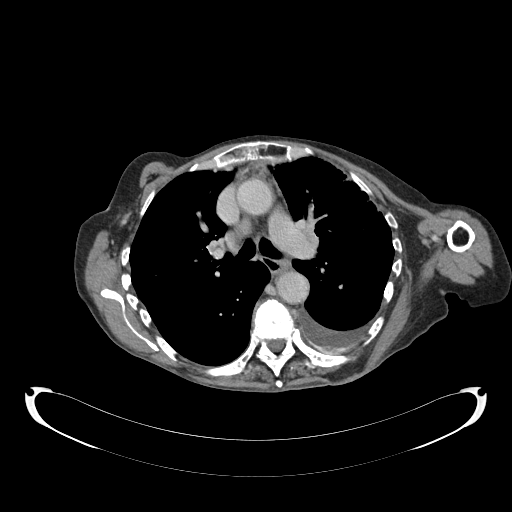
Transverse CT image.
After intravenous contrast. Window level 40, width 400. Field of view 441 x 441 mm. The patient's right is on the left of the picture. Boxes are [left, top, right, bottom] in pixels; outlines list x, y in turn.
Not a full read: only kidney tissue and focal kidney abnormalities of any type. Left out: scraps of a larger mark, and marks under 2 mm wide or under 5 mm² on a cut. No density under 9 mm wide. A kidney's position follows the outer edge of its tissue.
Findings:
The slice lies above the level of the kidneys, by about 13 cm; no kidney tissue is cut.